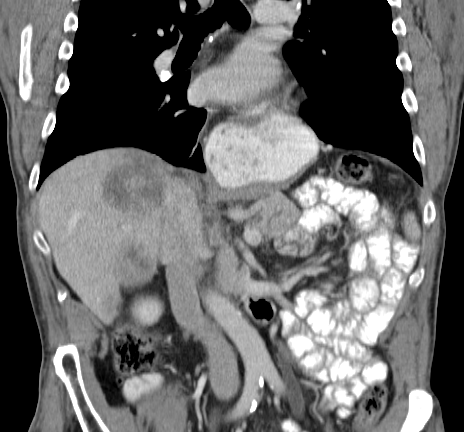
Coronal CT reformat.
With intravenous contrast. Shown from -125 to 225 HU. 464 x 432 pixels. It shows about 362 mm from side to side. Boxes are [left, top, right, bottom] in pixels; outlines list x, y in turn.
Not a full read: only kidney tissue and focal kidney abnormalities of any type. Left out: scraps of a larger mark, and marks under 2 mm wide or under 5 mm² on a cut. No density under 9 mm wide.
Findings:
The right renal parenchyma is at [130, 297, 163, 327]. No left kidney on this image.
The right kidney shows no marked lesion here.